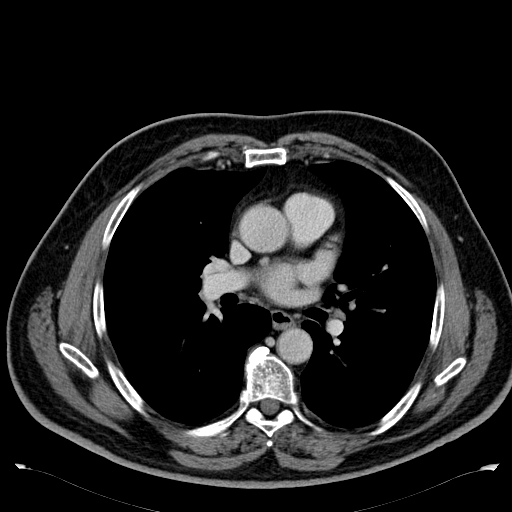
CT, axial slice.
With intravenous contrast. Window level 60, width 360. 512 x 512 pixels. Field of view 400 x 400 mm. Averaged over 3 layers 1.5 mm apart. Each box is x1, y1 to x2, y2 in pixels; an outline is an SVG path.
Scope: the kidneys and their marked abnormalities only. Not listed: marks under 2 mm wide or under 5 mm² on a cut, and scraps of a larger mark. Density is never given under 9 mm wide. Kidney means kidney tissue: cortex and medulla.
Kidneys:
The slice lies above the level of the kidneys, by about 14 cm; no kidney tissue is cut.